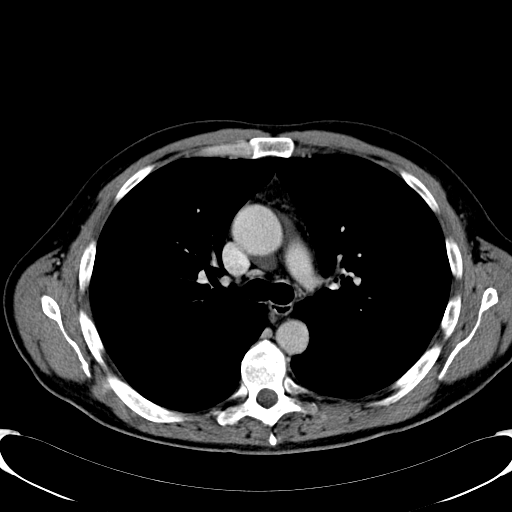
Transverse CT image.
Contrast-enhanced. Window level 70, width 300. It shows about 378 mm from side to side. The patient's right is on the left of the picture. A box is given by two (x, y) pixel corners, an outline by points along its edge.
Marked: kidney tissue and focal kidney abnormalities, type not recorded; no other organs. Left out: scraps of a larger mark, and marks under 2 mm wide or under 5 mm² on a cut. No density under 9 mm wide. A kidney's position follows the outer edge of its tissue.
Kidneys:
The slice lies above the level of the kidney, by about 18 cm; no kidney tissue is cut.